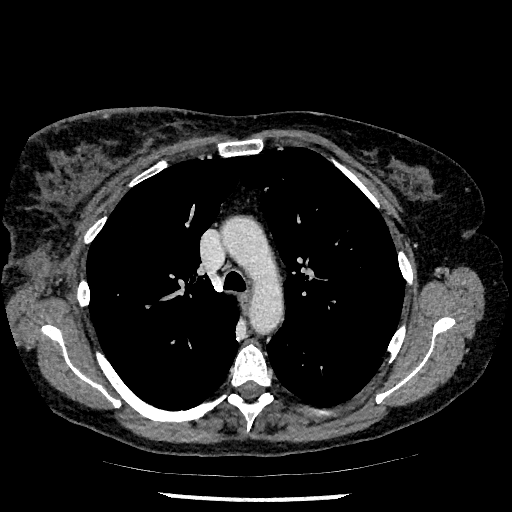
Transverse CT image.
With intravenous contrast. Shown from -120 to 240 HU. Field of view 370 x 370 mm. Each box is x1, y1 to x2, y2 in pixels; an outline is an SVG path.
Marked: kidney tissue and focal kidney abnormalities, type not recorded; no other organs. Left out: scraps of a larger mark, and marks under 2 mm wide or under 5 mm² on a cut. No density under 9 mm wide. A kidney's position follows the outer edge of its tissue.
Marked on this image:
The slice lies above the level of the kidneys, by about 18 cm; no kidney tissue is cut.